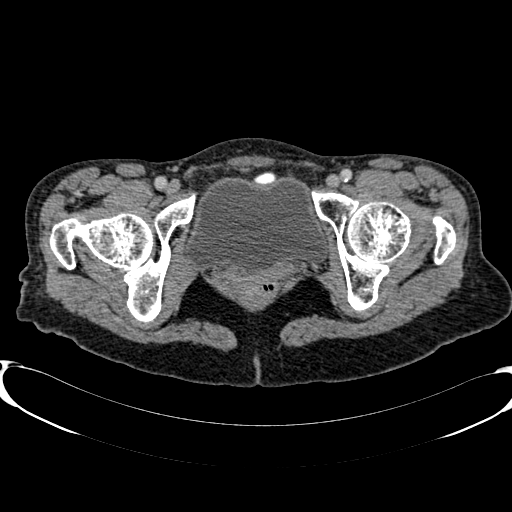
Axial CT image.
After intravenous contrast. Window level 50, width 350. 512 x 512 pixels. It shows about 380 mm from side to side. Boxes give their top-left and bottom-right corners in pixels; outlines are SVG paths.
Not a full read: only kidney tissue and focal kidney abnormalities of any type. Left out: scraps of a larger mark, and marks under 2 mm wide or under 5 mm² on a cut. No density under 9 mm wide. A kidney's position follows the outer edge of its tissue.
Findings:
The slice lies below the level of the kidneys, by roughly 16 cm; no kidney tissue is cut.